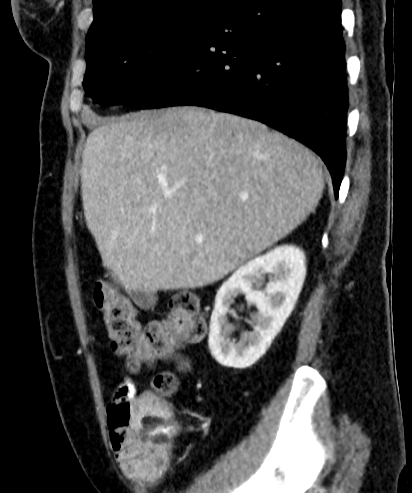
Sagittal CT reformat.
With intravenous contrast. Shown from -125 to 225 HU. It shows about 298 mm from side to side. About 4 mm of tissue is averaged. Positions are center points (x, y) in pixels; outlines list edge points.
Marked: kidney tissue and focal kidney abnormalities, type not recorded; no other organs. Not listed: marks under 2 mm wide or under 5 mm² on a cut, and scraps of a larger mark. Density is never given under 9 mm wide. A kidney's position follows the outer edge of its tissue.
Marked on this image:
Right kidney tissue: outline (282, 246) (292, 246) (298, 249) (302, 253) (306, 264) (304, 281) (297, 300) (287, 320) (267, 349) (256, 362) (246, 368) (233, 368) (222, 364) (216, 360) (210, 349) (209, 344) (210, 321) (215, 305) (217, 291) (220, 290) (222, 285) (238, 269) (245, 266) (268, 251).
The right kidney shows no marked abnormality here.